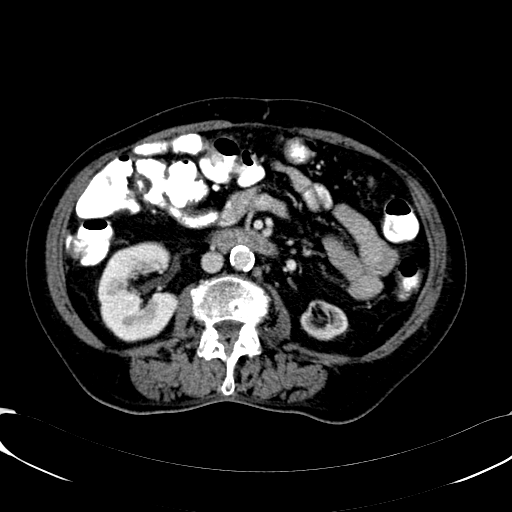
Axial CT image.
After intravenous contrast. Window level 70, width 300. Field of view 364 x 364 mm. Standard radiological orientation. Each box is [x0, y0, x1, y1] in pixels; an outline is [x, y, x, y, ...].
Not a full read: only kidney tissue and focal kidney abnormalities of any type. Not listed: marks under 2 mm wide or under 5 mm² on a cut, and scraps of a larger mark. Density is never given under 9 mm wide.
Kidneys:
Right kidney [97, 244, 179, 342], at the level of its middle third. The left renal parenchyma is at [299, 299, 350, 342].
No focal abnormality is marked in either kidney on this image.